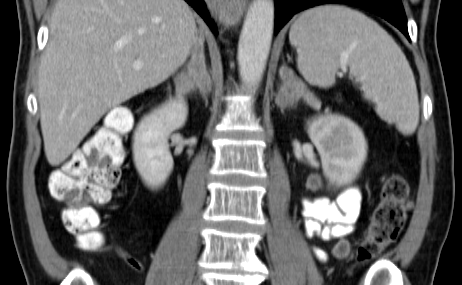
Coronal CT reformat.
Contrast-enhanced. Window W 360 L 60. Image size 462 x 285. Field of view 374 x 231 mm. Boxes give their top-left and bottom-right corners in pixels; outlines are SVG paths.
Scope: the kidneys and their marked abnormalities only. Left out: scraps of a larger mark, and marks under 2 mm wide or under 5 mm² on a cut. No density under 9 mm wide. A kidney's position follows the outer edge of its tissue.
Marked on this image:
Right kidney tissue: x1=131 y1=98 x2=189 y2=191. Left kidney x1=305 y1=112 x2=370 y2=191.
No lesion is recorded in either kidney on this cut.